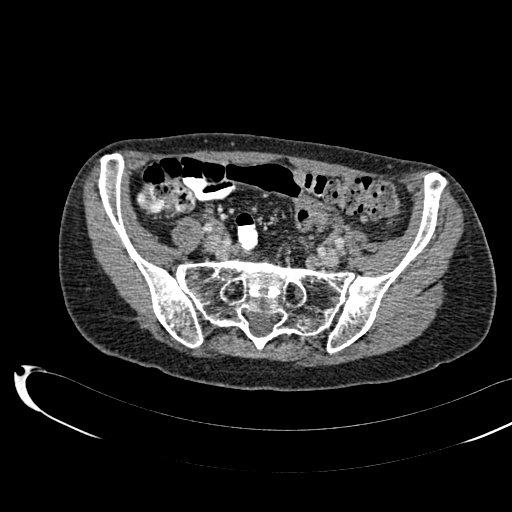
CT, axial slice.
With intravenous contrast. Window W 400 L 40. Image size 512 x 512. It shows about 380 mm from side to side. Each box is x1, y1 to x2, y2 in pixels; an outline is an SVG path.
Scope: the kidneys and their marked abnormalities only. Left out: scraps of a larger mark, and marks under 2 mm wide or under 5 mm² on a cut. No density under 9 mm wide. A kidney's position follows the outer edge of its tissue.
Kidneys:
No kidney is on this slice, which lies roughly 10 cm below the level of the kidneys.